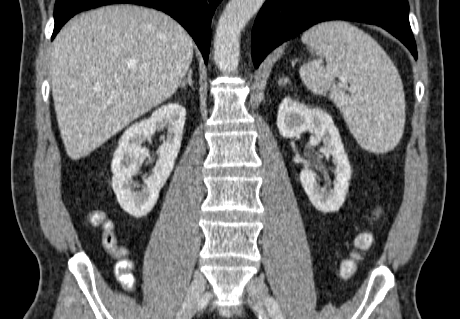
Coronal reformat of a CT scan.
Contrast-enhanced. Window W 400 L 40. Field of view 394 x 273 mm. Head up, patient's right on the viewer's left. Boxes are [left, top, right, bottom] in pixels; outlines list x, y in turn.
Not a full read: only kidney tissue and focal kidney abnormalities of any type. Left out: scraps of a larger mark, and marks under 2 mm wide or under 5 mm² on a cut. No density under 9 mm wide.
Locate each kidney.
Right kidney tissue: [109, 101, 188, 218]. The left renal parenchyma is at [275, 100, 353, 216].
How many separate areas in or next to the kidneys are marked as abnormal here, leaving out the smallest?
None.
No focal abnormality is recorded in either kidney on this cut.